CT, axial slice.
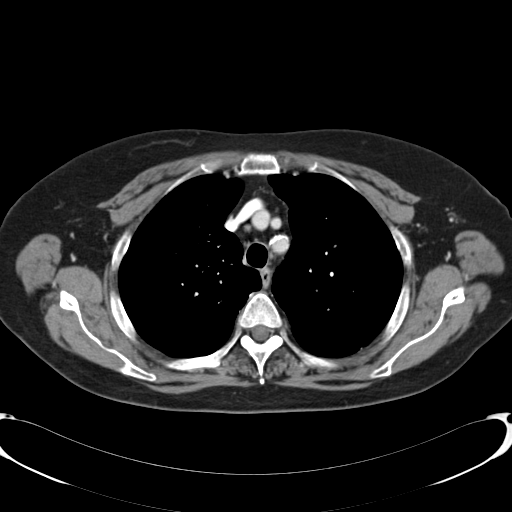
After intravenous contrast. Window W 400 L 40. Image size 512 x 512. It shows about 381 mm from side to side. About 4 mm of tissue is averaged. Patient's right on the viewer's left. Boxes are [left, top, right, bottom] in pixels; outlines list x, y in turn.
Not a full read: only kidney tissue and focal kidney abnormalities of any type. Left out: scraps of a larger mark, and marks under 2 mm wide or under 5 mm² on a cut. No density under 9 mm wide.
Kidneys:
No kidney is on this slice, which lies roughly 20 cm above the level of the kidney.